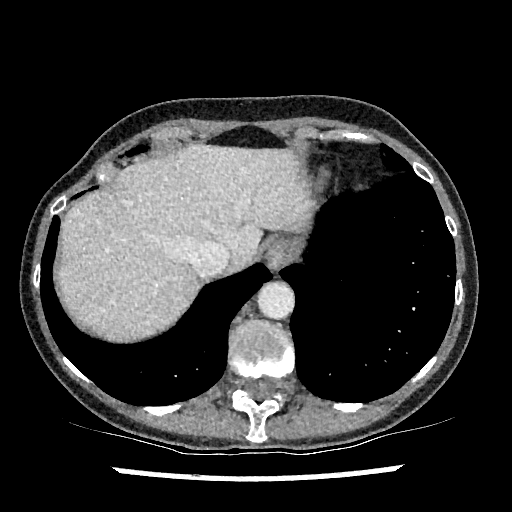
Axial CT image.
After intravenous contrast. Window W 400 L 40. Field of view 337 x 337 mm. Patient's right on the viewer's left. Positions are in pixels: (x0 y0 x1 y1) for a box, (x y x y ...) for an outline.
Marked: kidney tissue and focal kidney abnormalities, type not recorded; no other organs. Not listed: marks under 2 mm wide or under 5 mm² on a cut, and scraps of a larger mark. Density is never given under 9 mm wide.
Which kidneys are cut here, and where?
The slice lies above the level of the kidneys, by less than 3 cm; no kidney tissue is cut.
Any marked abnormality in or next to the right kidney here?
No.
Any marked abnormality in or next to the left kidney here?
No.